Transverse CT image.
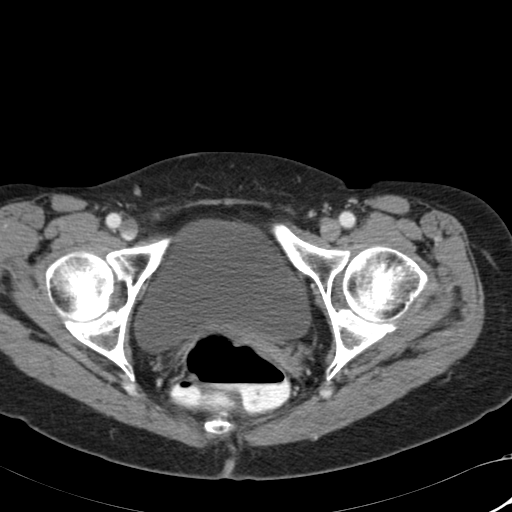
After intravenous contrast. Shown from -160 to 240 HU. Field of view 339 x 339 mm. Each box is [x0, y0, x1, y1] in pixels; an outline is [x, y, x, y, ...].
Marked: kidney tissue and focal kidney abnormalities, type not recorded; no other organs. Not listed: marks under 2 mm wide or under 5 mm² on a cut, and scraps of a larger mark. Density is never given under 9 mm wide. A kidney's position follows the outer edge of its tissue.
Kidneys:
This slice is roughly 17 cm below the level of the kidney and shows no kidney.